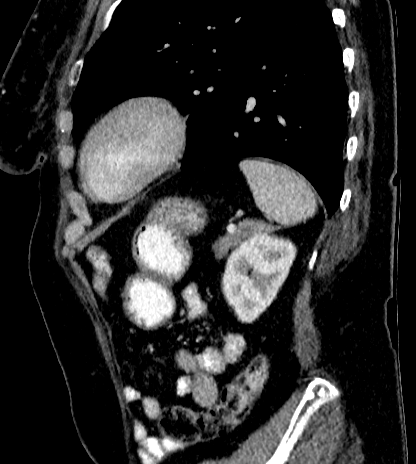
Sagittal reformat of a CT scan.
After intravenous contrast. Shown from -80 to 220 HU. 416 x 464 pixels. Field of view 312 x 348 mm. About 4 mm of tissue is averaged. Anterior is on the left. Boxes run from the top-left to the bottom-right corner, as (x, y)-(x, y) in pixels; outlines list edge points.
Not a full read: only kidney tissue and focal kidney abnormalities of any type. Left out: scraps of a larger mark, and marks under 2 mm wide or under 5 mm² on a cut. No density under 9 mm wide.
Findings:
Left kidney (220, 232)-(298, 324).
No abnormality is recorded in the left kidney on this cut.